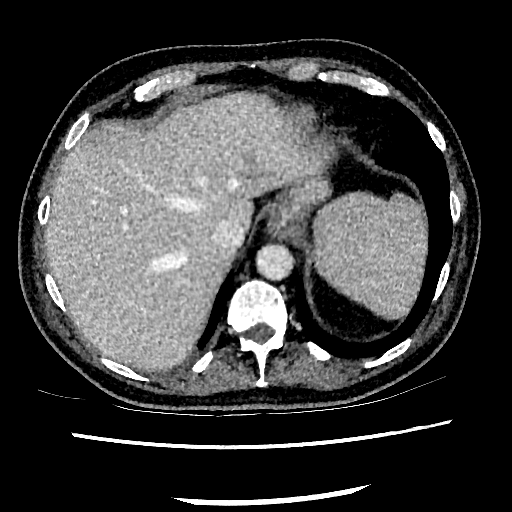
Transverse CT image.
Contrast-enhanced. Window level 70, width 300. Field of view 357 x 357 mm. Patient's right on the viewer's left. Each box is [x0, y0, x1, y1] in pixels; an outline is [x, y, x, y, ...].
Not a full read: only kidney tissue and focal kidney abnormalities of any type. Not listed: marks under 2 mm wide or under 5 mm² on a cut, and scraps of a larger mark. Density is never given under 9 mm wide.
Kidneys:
This slice is about 3 cm above the level of the kidneys and shows no kidney.